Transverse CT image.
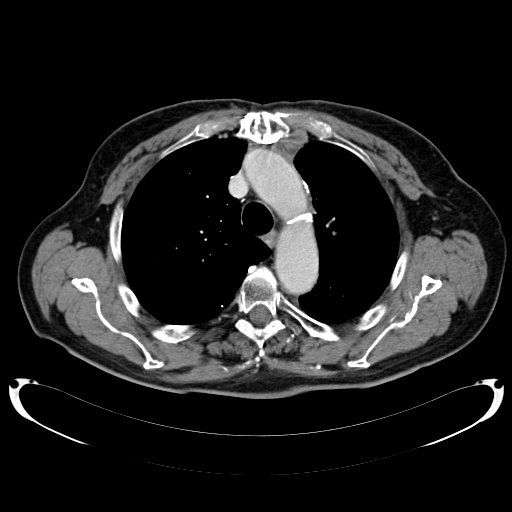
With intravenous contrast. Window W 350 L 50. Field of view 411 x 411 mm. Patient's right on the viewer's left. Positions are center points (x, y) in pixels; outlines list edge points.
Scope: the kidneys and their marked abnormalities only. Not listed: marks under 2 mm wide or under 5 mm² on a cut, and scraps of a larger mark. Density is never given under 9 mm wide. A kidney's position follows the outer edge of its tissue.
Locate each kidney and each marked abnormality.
This slice is about 20 cm above the level of the kidneys and shows no kidney.